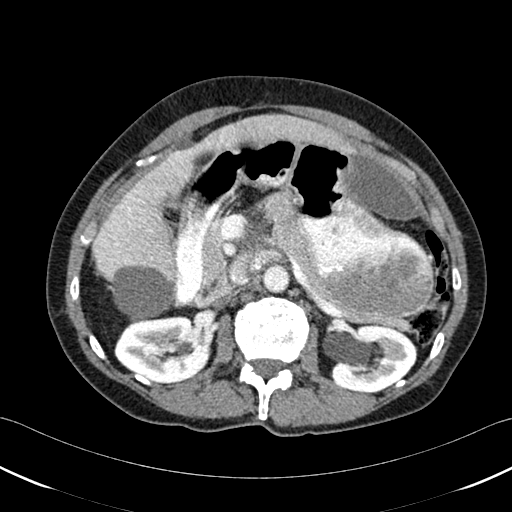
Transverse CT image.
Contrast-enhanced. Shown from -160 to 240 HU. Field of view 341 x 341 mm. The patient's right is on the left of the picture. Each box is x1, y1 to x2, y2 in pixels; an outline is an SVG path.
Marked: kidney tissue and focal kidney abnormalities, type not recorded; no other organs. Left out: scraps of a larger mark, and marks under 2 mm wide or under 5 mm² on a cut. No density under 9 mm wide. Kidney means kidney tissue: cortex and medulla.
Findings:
Right kidney tissue: outline M171 318L188 319L192 332L188 338L179 342L170 343L162 348L160 351L167 358L184 359L191 356L197 350L204 349L207 354V361L197 373L187 377L186 380L160 383L150 381V379H147L145 378V376L130 368L123 366L119 362L115 355V348L124 333L132 325L146 320Z, cut through its mid portion. Left kidney tissue: outline M359 327H383L395 330L410 340L416 349V361L408 372L378 391H352L349 388L338 383L333 378V368L336 364H347L354 370L363 373L376 365L385 354L384 352L378 348L376 343L372 341H362L356 336L355 332Z; the slice crosses its mid portion.
No lesion is recorded in either kidney on this cut.